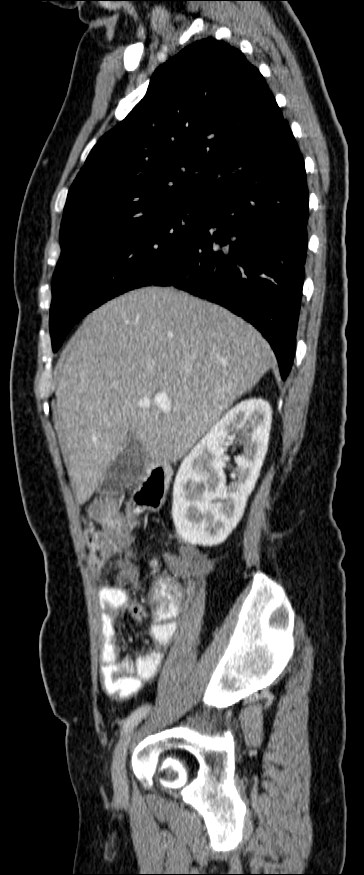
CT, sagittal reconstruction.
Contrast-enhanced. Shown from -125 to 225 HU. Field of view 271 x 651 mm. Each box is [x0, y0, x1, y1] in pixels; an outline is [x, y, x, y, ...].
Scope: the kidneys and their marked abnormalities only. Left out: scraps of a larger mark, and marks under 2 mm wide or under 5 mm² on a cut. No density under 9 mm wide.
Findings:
Right kidney tissue: [171, 395, 274, 548].
No focal lesion is recorded in the right kidney on this cut.